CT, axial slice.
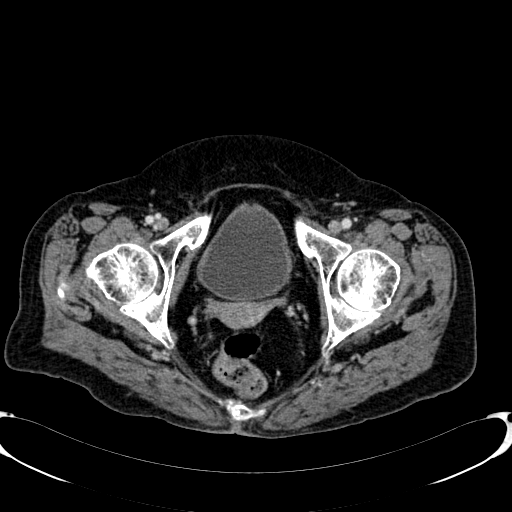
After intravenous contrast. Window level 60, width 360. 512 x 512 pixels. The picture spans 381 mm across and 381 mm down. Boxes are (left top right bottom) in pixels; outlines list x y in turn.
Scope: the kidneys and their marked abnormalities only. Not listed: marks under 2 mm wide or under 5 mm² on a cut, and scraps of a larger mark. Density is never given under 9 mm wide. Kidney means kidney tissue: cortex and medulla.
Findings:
This slice is roughly 14 cm below the level of the kidney and shows no kidney.